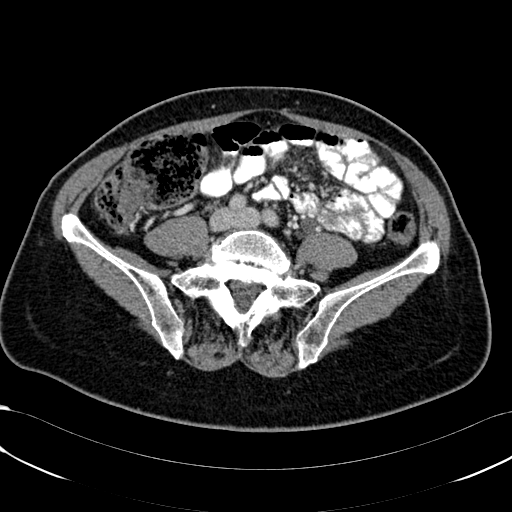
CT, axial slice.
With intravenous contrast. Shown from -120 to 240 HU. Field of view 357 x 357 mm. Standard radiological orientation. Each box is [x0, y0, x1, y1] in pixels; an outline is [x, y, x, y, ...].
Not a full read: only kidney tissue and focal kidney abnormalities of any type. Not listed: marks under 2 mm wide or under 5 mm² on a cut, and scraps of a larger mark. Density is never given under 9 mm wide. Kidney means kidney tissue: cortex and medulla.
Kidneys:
No kidney is on this slice, which lies less than 3 cm below the level of the kidneys.